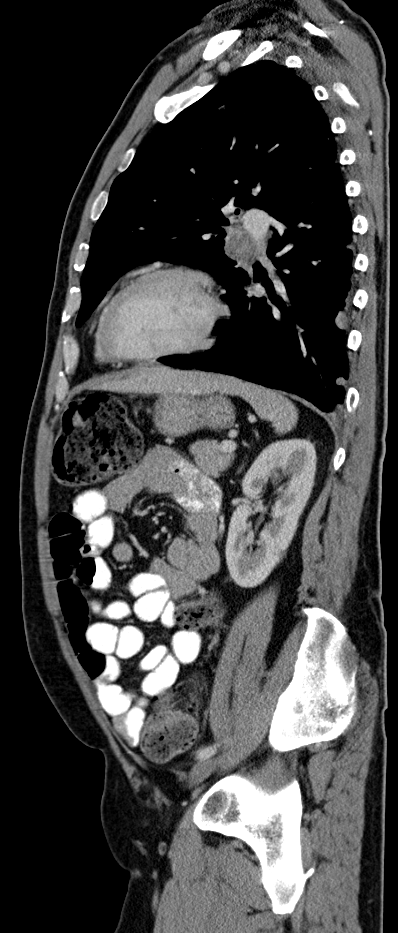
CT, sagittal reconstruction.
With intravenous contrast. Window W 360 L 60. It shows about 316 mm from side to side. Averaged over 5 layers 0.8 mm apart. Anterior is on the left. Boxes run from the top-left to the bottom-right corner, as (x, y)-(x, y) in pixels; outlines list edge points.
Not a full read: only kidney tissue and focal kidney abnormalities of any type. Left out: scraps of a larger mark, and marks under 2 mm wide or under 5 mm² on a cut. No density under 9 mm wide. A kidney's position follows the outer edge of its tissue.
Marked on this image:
Left kidney (223, 437)-(318, 589).
[{"finding": "abnormality", "kidney": "left", "site": "posterior lower pole", "size": "7 x 4 mm", "location": "(274, 550)-(285, 557)"}]